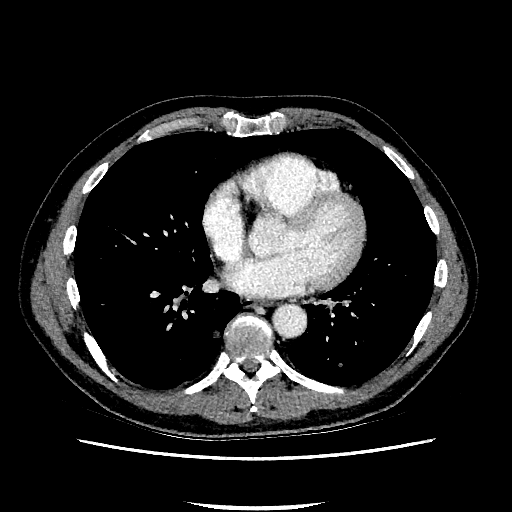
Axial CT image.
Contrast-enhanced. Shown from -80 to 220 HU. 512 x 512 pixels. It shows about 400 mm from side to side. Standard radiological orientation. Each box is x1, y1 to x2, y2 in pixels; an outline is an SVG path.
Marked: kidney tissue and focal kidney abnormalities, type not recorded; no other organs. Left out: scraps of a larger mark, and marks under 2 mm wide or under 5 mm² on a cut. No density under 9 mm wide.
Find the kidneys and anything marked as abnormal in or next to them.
No kidney is on this slice, which lies roughly 10 cm above the level of the kidneys.